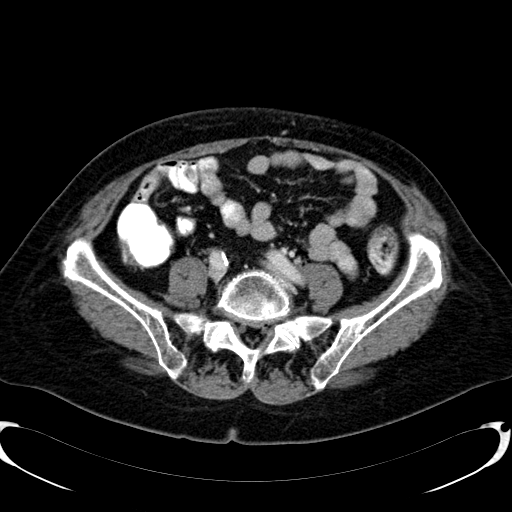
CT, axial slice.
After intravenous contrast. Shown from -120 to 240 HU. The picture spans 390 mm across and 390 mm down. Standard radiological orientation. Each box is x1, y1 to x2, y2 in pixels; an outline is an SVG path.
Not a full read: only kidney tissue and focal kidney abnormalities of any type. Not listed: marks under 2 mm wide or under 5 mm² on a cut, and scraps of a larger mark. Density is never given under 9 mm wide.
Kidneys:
The slice lies below the level of the kidney, by about 5 cm; no kidney tissue is cut.